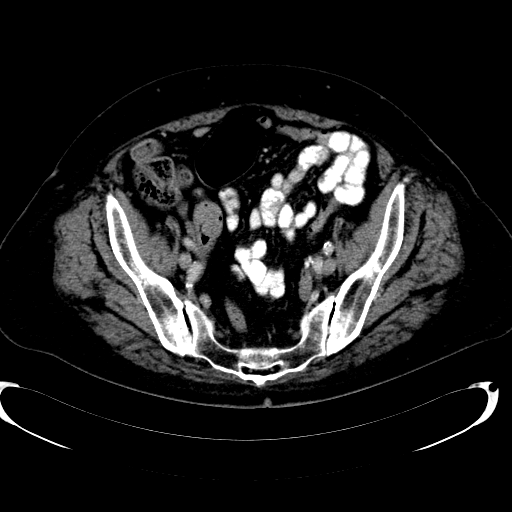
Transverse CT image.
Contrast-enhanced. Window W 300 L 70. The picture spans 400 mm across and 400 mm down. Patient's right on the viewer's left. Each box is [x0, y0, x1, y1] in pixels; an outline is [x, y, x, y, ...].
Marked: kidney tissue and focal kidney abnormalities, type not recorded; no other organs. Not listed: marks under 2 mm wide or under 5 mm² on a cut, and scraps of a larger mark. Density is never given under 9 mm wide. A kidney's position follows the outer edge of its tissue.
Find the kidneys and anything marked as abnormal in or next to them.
This slice is roughly 7 cm below the level of the kidneys and shows no kidney.